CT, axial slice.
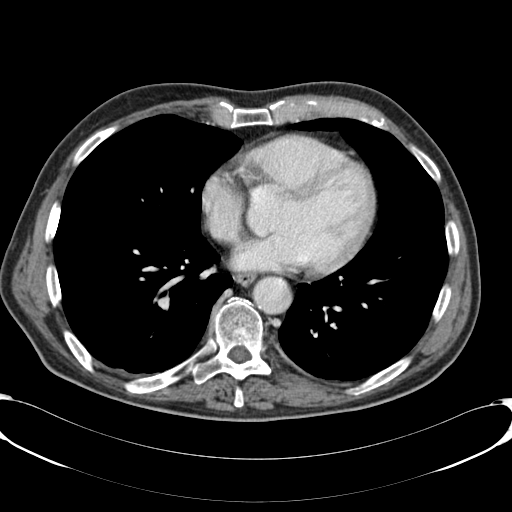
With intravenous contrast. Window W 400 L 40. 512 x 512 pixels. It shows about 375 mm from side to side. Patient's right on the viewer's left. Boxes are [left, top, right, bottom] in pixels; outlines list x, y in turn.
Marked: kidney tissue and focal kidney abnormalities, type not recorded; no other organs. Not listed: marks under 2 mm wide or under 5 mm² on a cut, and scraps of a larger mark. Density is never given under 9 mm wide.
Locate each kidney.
This slice is about 10 cm above the level of the kidneys and shows no kidney.
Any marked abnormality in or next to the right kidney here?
No.
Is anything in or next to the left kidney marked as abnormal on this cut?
No.